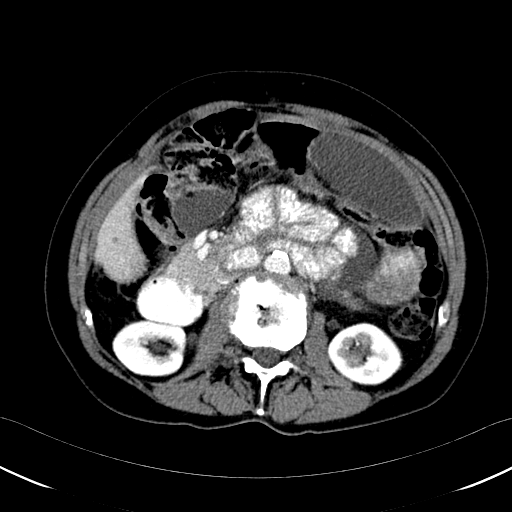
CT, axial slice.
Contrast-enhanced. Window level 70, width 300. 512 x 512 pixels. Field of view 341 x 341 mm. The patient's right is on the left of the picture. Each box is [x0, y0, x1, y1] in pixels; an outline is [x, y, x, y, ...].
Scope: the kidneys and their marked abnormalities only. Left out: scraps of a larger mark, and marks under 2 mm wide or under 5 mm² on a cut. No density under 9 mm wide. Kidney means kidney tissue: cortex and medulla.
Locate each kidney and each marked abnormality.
Right kidney [111, 319, 188, 378]. Left kidney tissue: [326, 321, 403, 386], at the level of its lower third.
No focal abnormality is marked in either kidney on this image.